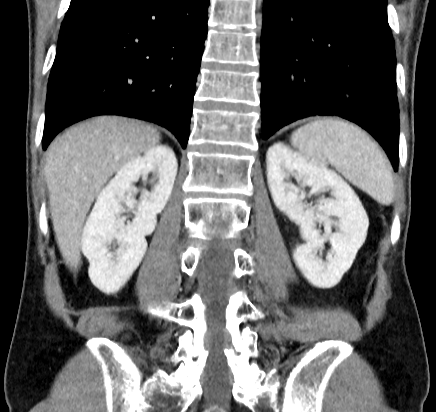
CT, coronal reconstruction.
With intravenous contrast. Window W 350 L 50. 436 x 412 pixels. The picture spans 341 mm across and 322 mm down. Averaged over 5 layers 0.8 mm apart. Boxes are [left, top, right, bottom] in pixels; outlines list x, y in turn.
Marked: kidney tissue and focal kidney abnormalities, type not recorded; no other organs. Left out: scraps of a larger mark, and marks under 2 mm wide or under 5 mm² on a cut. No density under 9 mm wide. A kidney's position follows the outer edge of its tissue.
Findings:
Right kidney tissue: [80, 144, 180, 294]. Left kidney [265, 141, 371, 290].
No focal lesion is recorded in either kidney on this cut.